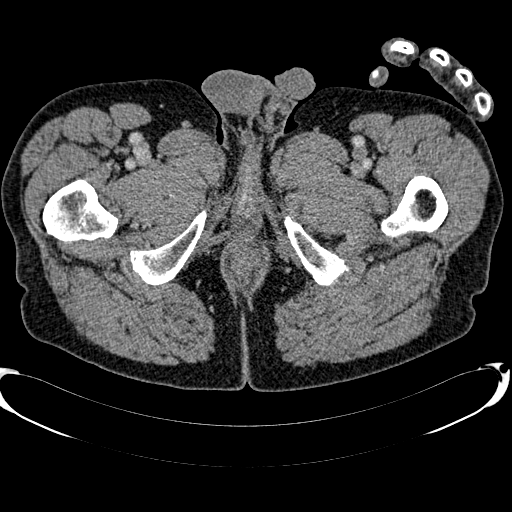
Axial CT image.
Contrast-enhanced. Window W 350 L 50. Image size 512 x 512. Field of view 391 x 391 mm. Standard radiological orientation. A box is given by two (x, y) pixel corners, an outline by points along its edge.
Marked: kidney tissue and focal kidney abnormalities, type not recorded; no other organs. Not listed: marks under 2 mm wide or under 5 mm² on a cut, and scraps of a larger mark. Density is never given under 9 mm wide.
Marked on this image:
This slice is roughly 24 cm below the level of the kidneys and shows no kidney.